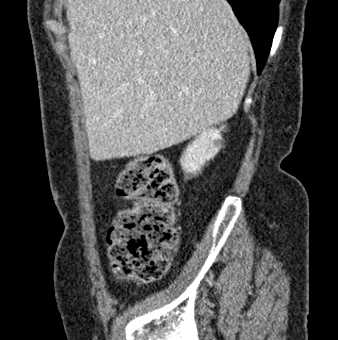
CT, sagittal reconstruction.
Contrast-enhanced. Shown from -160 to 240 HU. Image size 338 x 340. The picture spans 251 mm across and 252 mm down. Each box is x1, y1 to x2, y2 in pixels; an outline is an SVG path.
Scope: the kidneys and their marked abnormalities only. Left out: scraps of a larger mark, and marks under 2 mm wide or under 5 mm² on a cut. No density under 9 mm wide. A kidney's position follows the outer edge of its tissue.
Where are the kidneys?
The right renal parenchyma is at x1=179 y1=126 x2=224 y2=180.
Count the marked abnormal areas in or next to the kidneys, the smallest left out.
One.
- Right renal focal abnormality, at x1=213 y1=138 x2=224 y2=149; seen only at its margin on this cut.